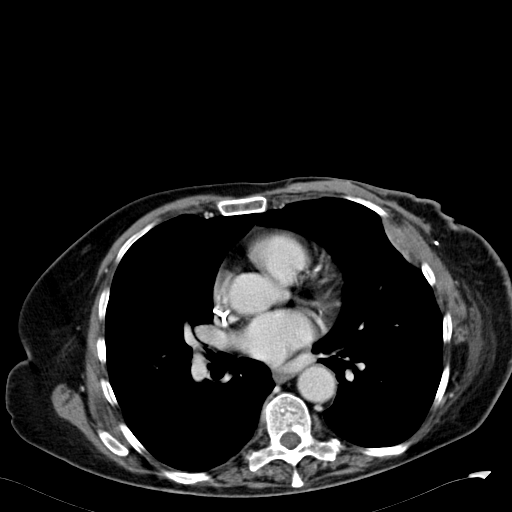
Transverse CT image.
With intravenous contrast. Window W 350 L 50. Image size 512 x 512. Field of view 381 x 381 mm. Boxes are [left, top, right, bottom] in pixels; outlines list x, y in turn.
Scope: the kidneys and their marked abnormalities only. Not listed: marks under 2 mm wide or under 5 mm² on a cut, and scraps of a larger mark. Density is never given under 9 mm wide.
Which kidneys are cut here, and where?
The slice lies above the level of the kidneys, by about 9 cm; no kidney tissue is cut.
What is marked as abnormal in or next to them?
None.